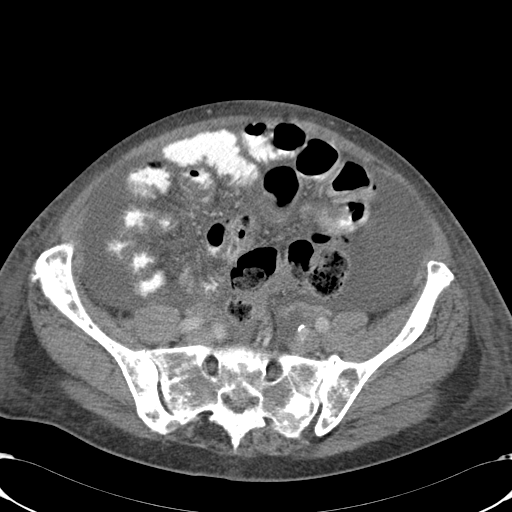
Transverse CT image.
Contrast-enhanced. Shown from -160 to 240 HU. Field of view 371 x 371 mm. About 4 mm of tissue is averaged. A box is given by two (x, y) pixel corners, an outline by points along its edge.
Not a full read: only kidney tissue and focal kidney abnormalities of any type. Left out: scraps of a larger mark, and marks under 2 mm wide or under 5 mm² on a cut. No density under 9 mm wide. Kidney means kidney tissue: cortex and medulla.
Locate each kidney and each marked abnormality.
No kidney is on this slice, which lies roughly 6 cm below the level of the kidneys.